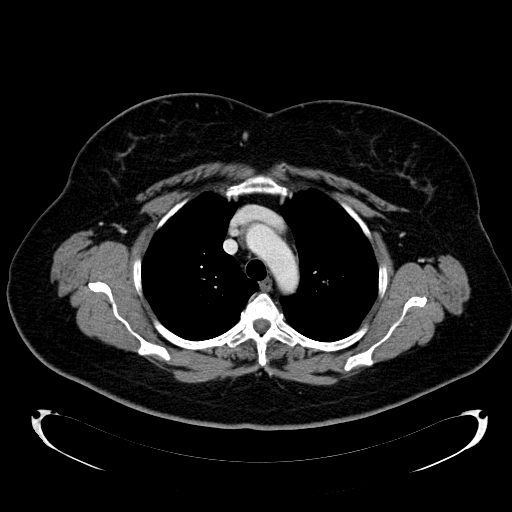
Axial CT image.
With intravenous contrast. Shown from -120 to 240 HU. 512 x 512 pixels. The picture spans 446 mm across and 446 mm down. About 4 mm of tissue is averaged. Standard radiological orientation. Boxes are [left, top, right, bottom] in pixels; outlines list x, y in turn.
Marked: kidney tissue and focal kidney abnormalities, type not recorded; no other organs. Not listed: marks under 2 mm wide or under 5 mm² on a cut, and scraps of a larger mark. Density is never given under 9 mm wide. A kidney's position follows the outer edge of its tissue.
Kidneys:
No kidney is on this slice, which lies roughly 21 cm above the level of the kidneys.